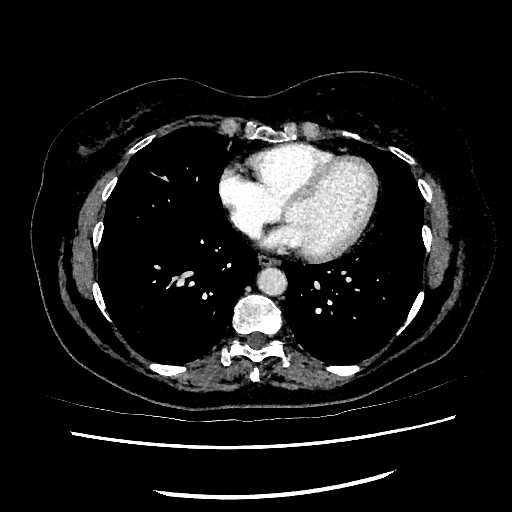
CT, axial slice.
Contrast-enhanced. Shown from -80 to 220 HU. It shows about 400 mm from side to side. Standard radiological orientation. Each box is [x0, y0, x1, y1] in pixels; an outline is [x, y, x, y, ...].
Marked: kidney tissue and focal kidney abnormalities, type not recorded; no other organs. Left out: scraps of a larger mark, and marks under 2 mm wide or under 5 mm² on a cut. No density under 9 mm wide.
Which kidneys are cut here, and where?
The slice lies above the level of the kidneys, by roughly 7 cm; no kidney tissue is cut.
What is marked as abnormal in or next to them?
None.